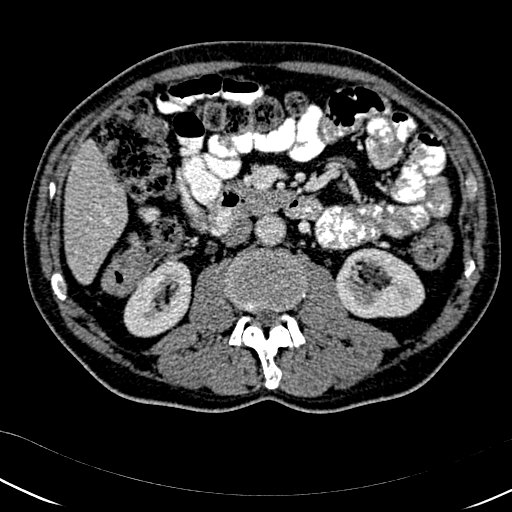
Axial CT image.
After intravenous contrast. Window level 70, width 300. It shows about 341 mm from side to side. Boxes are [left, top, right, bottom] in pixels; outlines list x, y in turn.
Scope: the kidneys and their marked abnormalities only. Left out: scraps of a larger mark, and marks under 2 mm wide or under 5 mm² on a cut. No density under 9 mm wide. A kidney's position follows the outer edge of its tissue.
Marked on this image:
Right kidney [123, 259, 193, 338]. Left kidney tissue: [335, 246, 426, 319].
No focal abnormality is marked in the right kidney on this image.